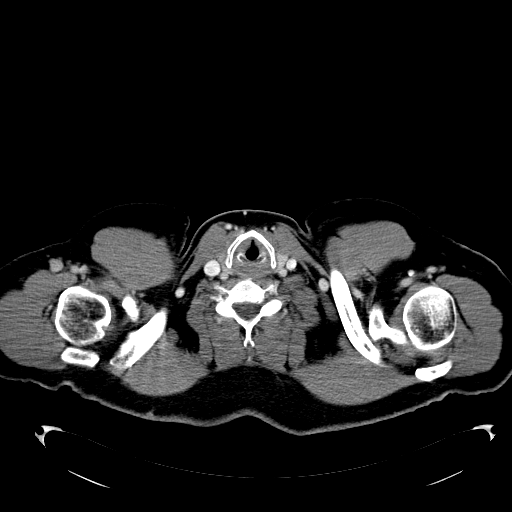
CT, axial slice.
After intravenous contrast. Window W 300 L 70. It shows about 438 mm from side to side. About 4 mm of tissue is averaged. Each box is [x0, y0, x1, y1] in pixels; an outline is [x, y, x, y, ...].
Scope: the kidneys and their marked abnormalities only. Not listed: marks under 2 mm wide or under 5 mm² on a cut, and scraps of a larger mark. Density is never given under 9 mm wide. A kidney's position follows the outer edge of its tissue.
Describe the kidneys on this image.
The slice lies above the level of the kidneys, by roughly 30 cm; no kidney tissue is cut.